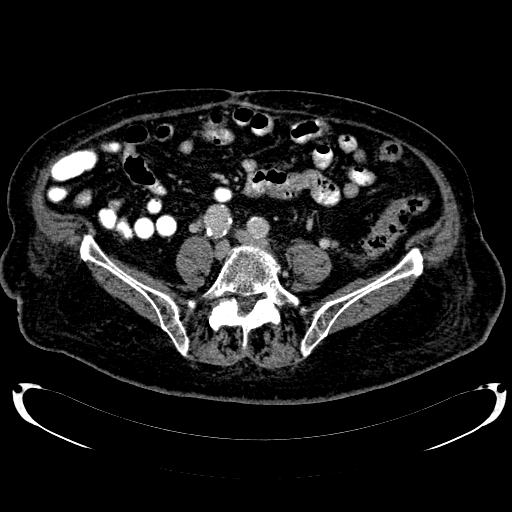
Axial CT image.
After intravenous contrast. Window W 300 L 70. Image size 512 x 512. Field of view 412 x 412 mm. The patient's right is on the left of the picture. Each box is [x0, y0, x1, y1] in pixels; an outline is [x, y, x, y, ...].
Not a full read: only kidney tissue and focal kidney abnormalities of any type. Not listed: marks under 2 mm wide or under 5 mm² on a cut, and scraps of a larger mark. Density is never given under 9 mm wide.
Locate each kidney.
The slice lies below the level of the kidneys, by roughly 4 cm; no kidney tissue is cut.
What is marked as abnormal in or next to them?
None.